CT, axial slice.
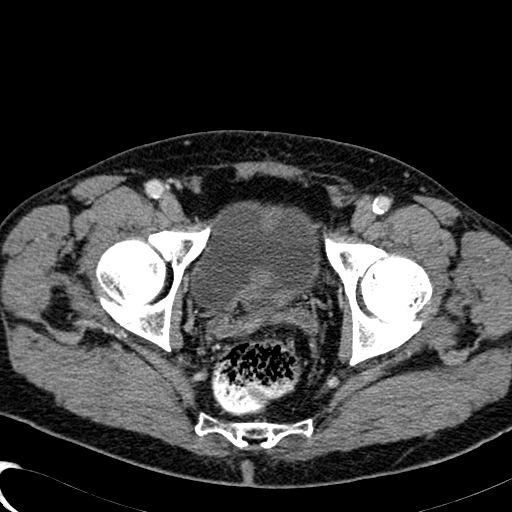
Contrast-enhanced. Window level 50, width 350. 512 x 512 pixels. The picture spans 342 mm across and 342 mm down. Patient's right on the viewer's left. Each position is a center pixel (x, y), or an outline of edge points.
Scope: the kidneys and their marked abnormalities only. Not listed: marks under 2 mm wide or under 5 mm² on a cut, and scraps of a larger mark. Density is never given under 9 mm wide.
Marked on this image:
The slice lies below the level of the kidneys, by roughly 14 cm; no kidney tissue is cut.